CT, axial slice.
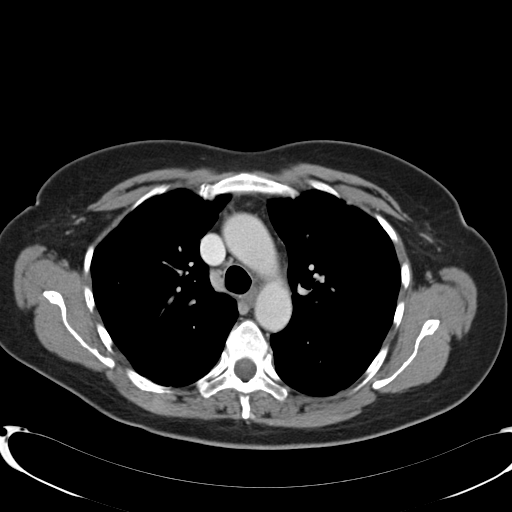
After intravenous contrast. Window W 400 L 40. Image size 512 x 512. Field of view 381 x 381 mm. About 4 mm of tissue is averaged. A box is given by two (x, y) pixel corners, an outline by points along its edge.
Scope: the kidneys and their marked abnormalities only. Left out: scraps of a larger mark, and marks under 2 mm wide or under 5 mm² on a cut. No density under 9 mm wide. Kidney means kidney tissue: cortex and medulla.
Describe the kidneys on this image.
The slice lies above the level of the kidneys, by roughly 18 cm; no kidney tissue is cut.